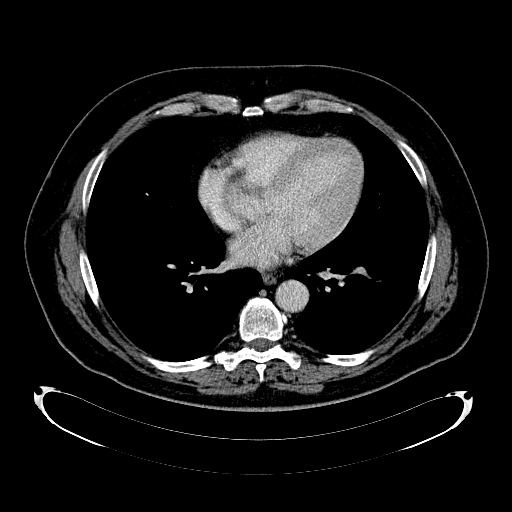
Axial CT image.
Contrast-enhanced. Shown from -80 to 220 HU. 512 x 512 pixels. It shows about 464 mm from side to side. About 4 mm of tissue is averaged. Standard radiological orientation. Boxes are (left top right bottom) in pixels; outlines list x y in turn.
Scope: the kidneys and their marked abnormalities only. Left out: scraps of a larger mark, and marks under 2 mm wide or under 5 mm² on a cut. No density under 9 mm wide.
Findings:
The slice lies above the level of the kidneys, by about 11 cm; no kidney tissue is cut.